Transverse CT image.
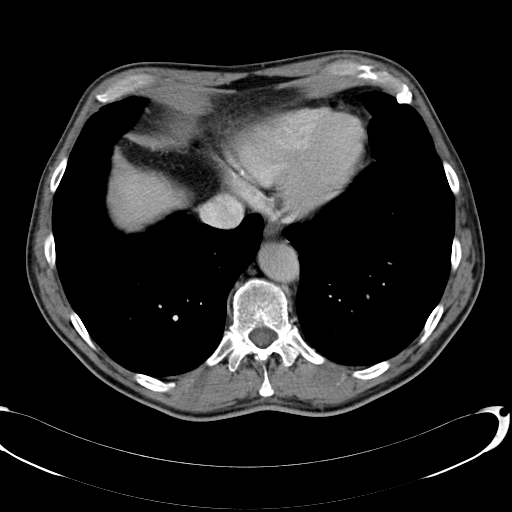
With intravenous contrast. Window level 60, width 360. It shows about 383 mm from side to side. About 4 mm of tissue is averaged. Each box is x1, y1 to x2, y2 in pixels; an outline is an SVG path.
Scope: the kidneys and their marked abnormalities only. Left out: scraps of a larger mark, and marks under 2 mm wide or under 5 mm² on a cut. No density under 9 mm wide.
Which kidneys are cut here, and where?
The slice lies above the level of the kidneys, by about 6 cm; no kidney tissue is cut.
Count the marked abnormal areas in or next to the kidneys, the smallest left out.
None.